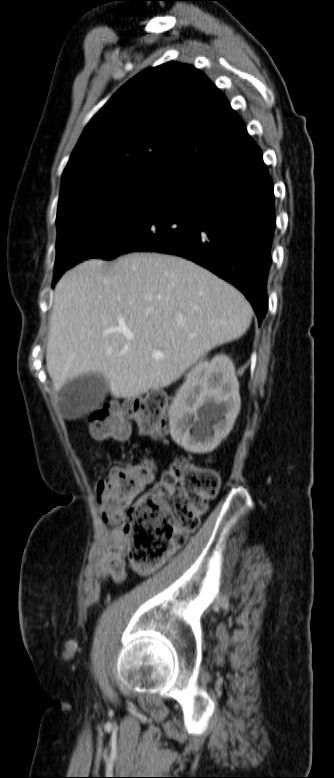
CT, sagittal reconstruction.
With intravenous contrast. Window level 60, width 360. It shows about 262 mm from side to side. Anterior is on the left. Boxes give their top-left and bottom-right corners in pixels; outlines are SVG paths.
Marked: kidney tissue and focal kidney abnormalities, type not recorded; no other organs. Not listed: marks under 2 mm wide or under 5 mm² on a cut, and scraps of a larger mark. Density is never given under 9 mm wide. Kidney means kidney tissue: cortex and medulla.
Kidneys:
Right kidney tissue: outline M216 355H226L231 359L233 363L240 392V412L232 426L231 431L214 450L205 454H193L184 450L172 438L169 424V406L173 397L187 375L198 362L201 360L210 359Z.
No lesion is recorded in the right kidney on this cut.